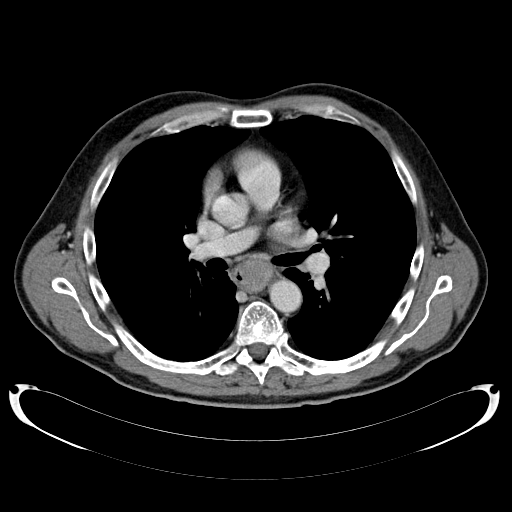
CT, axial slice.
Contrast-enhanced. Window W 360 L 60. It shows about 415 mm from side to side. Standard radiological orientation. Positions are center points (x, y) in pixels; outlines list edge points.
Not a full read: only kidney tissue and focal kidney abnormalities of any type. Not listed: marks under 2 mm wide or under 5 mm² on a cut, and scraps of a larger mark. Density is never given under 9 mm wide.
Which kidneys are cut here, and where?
No kidney is on this slice, which lies about 14 cm above the level of the kidneys.
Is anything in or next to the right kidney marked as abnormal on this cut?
No.
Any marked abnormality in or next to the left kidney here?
No.